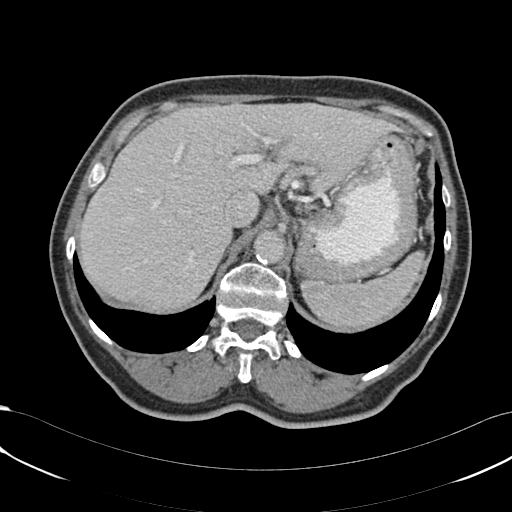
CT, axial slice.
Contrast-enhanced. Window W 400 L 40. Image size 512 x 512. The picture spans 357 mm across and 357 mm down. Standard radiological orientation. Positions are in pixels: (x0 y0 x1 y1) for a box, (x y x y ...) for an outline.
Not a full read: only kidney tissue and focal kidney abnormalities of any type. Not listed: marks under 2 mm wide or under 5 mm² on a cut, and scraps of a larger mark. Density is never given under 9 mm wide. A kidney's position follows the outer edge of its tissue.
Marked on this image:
The slice lies above the level of the kidneys, by about 3 cm; no kidney tissue is cut.